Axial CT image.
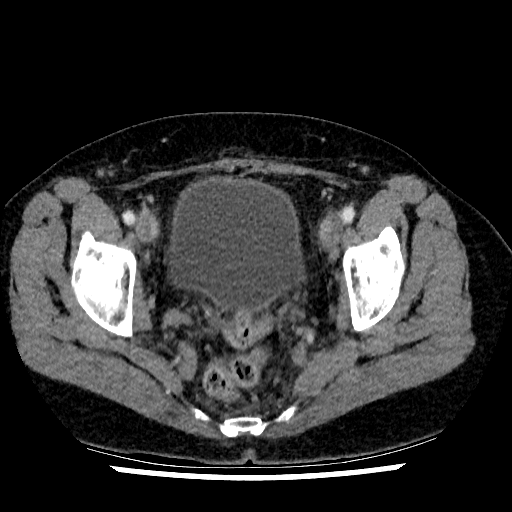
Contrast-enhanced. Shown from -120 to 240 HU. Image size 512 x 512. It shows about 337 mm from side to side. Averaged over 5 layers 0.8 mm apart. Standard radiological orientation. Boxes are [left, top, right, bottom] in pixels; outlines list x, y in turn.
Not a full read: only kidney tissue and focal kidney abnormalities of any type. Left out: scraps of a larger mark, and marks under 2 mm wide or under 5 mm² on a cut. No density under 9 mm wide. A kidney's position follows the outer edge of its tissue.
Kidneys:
No kidney is on this slice, which lies about 15 cm below the level of the kidneys.